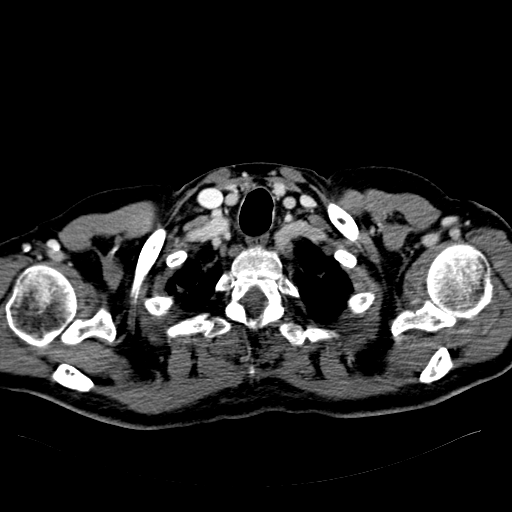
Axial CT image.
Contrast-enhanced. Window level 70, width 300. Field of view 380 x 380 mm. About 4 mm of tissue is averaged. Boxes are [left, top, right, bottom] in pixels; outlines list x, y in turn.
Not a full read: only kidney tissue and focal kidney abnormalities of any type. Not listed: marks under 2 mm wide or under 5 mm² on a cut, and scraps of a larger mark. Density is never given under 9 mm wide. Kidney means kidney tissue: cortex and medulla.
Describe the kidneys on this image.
This slice is about 26 cm above the level of the kidneys and shows no kidney.